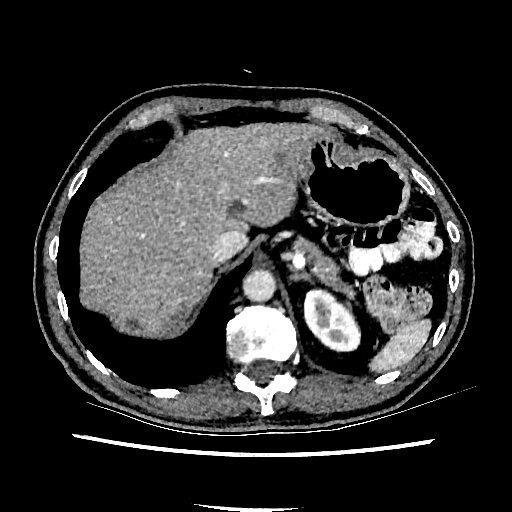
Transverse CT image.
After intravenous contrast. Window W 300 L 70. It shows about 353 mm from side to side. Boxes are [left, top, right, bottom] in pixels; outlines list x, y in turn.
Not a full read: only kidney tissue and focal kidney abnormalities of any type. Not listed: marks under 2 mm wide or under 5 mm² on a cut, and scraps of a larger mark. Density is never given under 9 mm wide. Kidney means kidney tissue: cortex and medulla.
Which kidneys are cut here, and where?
No right kidney on this image. The left renal parenchyma is at [303, 288, 363, 353], cut through its upper pole.
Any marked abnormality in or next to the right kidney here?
No.
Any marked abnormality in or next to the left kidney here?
None to list on this cut.